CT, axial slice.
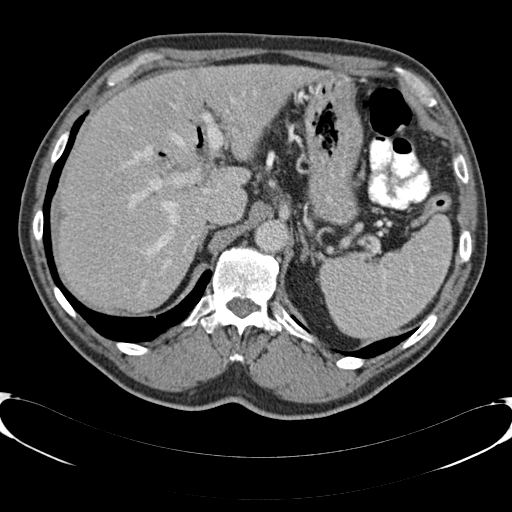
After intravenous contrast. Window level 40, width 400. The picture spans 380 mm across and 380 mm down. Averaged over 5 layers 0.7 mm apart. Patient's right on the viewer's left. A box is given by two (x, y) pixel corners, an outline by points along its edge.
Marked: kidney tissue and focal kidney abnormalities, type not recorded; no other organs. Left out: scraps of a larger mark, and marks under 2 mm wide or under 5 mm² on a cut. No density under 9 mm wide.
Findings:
No kidney is on this slice, which lies less than 3 cm above the level of the kidneys.